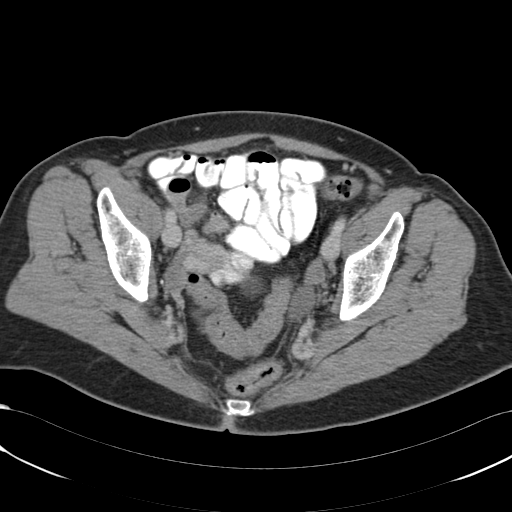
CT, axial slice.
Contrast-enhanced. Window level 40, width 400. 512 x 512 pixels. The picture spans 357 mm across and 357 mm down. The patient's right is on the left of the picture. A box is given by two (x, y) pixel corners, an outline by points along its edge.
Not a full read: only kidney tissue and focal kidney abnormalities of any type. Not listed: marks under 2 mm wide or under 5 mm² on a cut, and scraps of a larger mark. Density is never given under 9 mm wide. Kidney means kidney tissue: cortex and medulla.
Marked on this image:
No kidney is on this slice, which lies about 9 cm below the level of the kidneys.